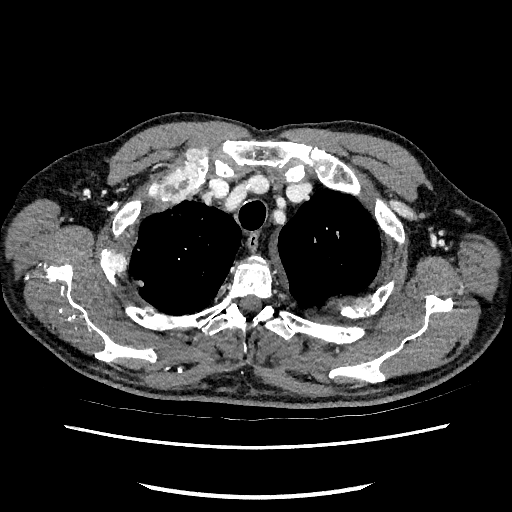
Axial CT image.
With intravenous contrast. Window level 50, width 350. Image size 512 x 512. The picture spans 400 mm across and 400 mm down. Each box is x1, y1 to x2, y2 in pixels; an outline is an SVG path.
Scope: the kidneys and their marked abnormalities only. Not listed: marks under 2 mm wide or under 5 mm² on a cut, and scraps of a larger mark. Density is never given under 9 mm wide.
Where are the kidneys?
This slice is roughly 21 cm above the level of the kidneys and shows no kidney.
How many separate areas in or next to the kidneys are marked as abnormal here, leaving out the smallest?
None.